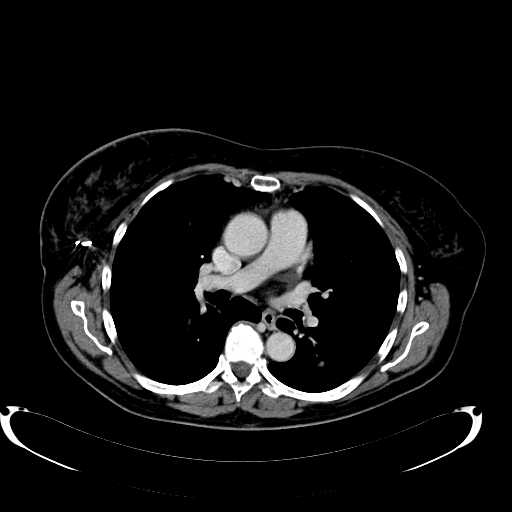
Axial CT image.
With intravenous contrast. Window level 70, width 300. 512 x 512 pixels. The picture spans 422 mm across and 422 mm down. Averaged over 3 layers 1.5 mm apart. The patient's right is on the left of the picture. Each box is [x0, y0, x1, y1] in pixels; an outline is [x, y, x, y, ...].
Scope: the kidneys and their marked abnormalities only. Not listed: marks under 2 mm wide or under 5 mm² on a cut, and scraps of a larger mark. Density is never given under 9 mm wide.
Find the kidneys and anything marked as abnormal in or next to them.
No kidney is on this slice, which lies about 12 cm above the level of the kidneys.